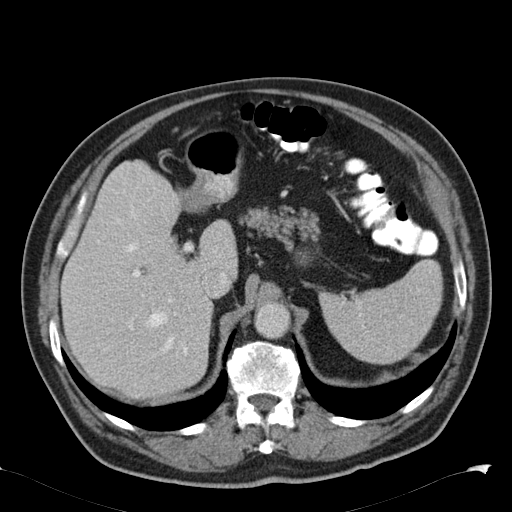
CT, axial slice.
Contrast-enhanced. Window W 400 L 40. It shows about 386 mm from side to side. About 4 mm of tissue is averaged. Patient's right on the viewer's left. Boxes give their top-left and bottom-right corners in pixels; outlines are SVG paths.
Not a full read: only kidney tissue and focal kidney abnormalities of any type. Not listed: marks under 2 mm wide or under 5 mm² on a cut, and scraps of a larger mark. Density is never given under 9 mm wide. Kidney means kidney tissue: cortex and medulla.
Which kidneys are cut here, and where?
This slice is roughly 3 cm above the level of the kidney and shows no kidney.
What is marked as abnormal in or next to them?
None.